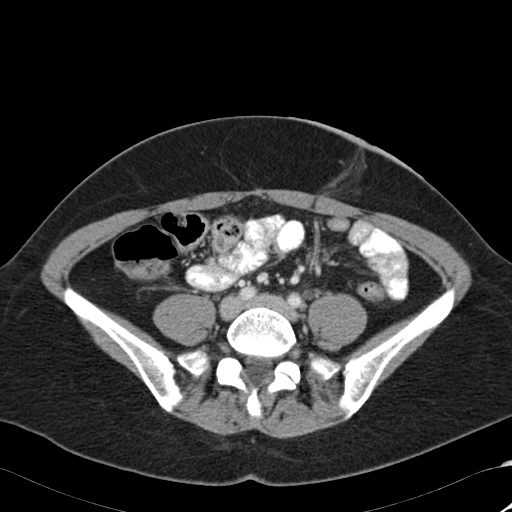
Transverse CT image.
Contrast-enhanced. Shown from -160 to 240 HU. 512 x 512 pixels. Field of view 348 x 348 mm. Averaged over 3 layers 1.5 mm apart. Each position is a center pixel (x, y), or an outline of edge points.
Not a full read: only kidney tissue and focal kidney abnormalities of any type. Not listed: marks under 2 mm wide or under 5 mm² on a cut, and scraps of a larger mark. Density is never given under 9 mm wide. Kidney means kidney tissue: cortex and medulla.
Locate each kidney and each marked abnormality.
This slice is less than 3 cm below the level of the kidneys and shows no kidney.